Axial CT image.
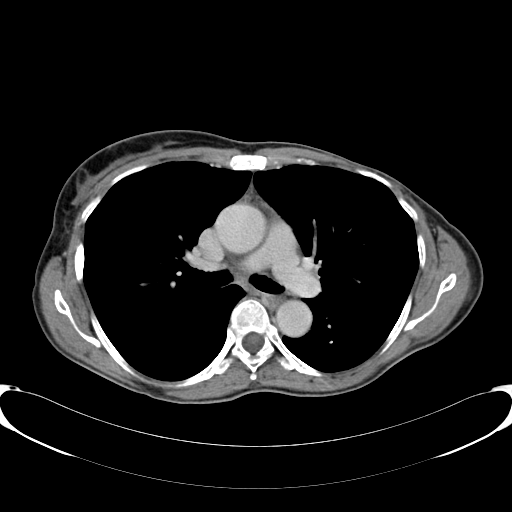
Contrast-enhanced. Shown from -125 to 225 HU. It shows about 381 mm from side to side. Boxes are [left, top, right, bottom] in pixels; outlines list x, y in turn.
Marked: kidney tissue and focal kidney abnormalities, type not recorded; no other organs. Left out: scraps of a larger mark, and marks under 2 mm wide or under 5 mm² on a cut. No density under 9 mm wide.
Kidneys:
This slice is roughly 14 cm above the level of the kidneys and shows no kidney.